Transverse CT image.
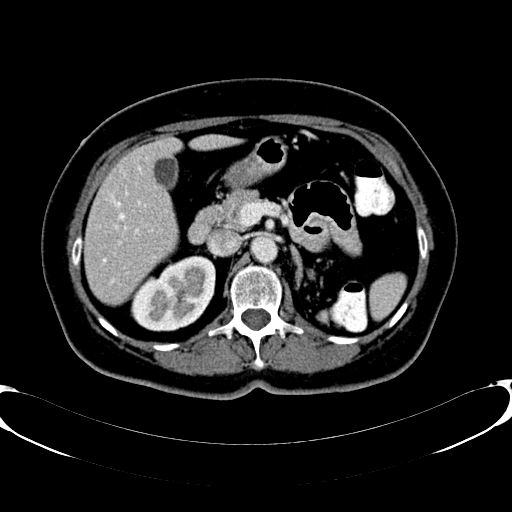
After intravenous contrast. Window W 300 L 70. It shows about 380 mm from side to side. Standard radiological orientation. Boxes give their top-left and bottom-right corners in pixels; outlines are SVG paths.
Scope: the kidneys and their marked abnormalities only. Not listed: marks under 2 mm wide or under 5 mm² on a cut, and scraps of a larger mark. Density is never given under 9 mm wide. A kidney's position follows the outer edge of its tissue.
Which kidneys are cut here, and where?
Right kidney x1=130 y1=254 x2=218 y2=334, cut through its upper third. No left kidney on this image.
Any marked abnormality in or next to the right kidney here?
No. The right kidney shows no marked abnormality here.
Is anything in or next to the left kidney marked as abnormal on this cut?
No.